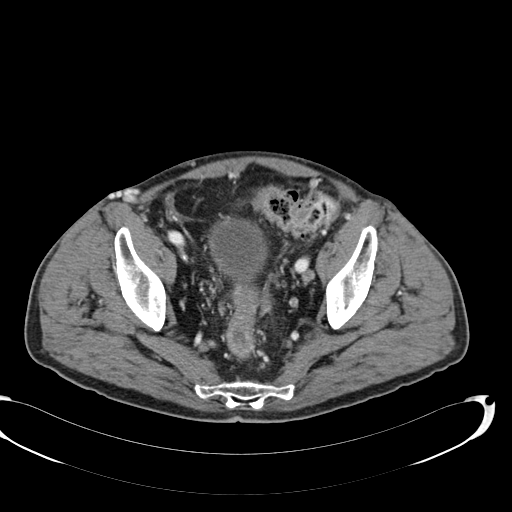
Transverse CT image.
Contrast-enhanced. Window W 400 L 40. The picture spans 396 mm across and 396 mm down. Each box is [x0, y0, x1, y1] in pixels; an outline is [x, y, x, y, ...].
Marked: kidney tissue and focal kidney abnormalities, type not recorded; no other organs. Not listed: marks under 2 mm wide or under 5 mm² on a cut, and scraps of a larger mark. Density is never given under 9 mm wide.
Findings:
The slice lies below the level of the kidney, by roughly 12 cm; no kidney tissue is cut.